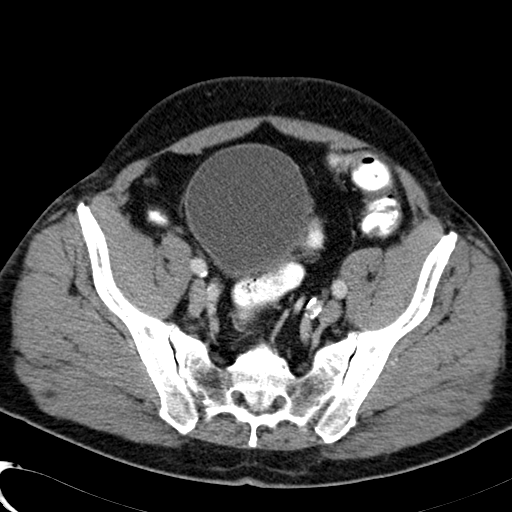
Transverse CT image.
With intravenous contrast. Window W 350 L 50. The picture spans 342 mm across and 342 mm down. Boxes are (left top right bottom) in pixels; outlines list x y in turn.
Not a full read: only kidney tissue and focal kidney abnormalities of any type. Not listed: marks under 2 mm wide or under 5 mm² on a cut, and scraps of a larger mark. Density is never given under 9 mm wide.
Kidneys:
The slice lies below the level of the kidneys, by roughly 8 cm; no kidney tissue is cut.